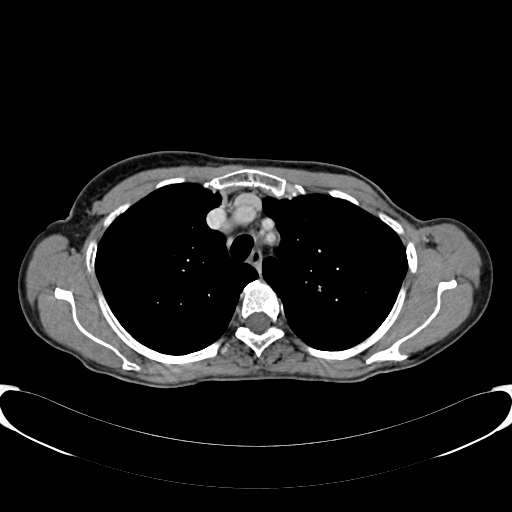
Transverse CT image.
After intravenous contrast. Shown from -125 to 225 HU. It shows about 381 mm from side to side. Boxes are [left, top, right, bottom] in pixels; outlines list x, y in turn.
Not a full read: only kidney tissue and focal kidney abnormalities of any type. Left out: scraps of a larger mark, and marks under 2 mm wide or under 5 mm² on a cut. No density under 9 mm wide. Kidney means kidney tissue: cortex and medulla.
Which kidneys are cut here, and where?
No kidney is on this slice, which lies about 19 cm above the level of the kidneys.
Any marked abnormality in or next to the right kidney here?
No.
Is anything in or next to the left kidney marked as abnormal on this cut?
No.